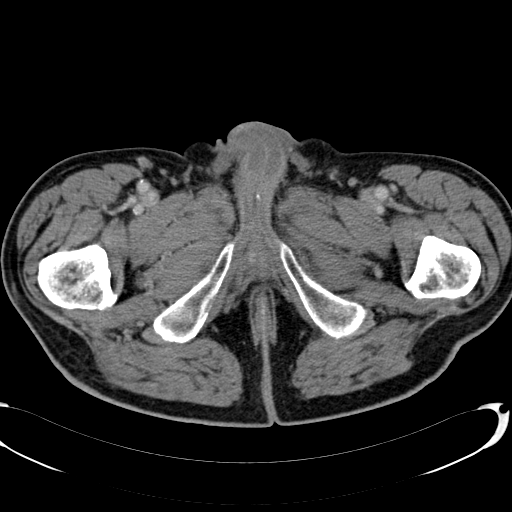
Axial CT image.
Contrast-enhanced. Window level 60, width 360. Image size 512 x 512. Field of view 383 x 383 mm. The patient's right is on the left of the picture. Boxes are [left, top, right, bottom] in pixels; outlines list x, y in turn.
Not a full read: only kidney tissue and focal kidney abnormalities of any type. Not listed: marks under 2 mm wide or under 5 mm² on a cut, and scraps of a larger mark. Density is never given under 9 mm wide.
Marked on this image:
The slice lies below the level of the kidneys, by about 16 cm; no kidney tissue is cut.